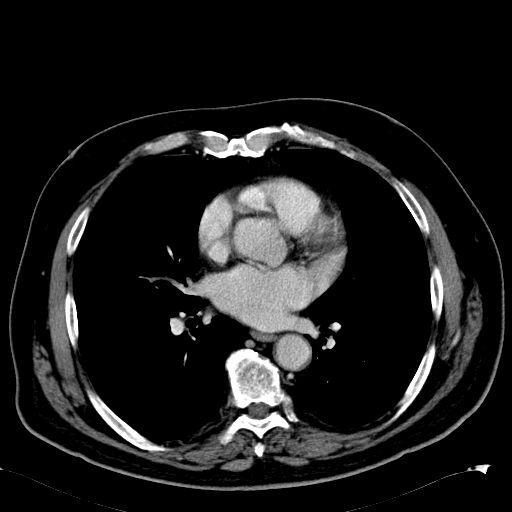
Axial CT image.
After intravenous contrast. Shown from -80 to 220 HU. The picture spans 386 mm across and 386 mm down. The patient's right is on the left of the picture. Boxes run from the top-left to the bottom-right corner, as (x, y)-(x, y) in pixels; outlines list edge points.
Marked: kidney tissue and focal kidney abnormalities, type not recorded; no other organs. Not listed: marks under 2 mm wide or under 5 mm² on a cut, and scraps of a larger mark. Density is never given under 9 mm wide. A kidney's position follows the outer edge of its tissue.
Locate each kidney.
The slice lies above the level of the kidney, by roughly 15 cm; no kidney tissue is cut.
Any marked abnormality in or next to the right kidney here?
No.
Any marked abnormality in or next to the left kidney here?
No.